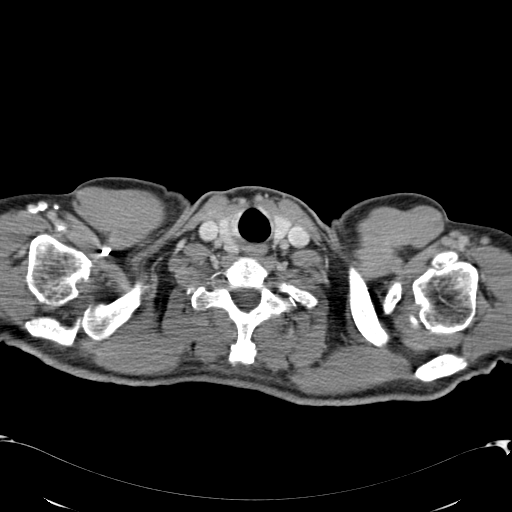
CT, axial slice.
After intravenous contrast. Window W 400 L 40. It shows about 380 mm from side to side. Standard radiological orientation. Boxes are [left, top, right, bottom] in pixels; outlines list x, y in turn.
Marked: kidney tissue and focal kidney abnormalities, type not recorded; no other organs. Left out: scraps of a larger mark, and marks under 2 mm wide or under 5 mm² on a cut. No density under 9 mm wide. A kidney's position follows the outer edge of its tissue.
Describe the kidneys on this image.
This slice is about 27 cm above the level of the kidneys and shows no kidney.